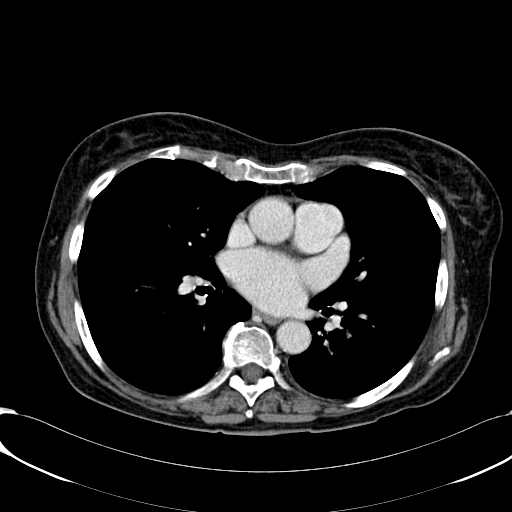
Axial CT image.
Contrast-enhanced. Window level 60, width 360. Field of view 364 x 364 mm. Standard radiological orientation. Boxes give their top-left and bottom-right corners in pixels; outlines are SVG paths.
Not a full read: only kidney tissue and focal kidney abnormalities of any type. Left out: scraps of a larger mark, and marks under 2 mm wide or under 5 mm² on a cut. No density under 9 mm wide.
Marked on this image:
This slice is about 15 cm above the level of the kidneys and shows no kidney.